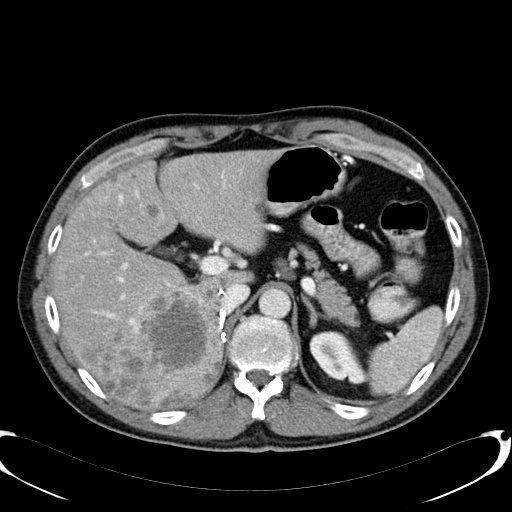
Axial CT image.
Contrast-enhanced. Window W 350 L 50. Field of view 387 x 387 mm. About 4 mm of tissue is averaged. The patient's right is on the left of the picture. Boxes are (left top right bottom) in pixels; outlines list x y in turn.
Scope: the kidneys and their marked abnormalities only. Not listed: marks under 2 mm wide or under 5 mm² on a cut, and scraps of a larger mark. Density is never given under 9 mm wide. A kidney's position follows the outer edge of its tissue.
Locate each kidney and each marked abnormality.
No right kidney on this image. The left renal parenchyma is at (309 330 368 386), at the level of its upper third.
The left kidney shows no marked focal lesion here.